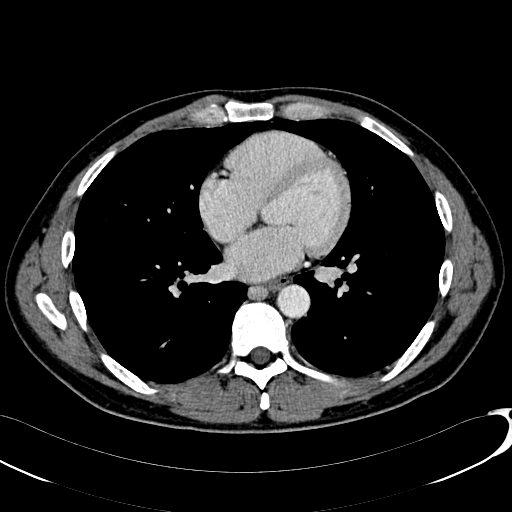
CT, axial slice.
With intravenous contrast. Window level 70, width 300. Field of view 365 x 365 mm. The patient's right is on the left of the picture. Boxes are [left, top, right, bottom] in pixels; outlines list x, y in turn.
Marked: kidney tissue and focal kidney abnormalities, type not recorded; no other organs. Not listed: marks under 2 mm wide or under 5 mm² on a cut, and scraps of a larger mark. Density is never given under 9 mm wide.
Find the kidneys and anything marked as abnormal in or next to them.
The slice lies above the level of the kidneys, by roughly 11 cm; no kidney tissue is cut.